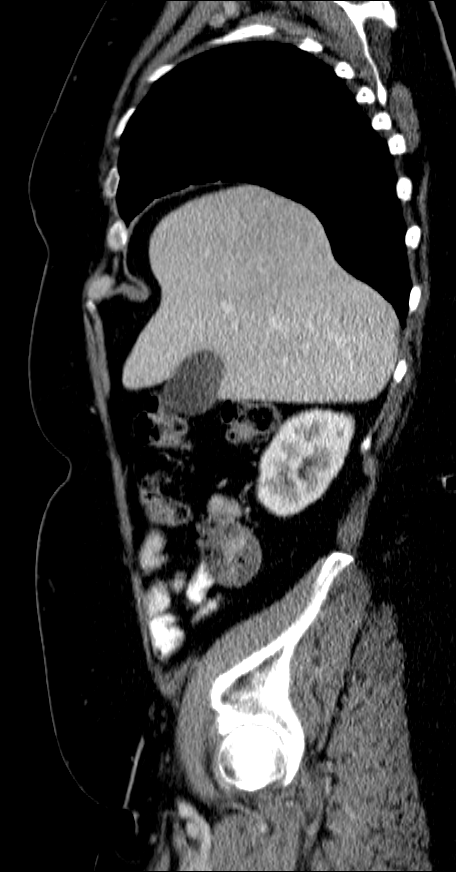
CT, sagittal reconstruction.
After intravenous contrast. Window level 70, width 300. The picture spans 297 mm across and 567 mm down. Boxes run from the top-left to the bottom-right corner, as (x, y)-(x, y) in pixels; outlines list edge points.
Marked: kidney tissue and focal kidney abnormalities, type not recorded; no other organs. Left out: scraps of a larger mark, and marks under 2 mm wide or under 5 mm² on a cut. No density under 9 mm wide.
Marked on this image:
Right kidney (255, 408)-(356, 520).
No focal abnormality is recorded in the right kidney on this cut.